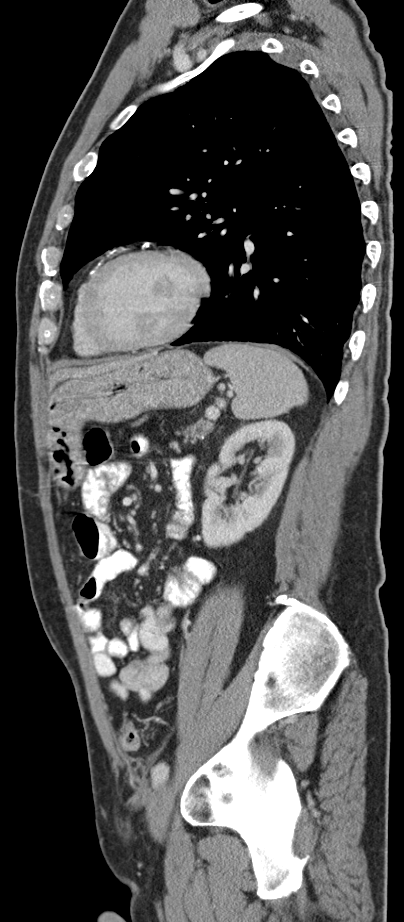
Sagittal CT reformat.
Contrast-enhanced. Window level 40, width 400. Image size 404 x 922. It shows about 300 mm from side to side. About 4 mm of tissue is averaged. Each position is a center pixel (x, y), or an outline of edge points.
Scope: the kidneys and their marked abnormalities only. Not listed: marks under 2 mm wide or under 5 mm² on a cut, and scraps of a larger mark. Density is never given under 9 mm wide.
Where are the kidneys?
Left kidney tissue: outline (257, 421) (282, 422) (288, 426) (288, 428) (293, 434) (294, 454) (289, 464) (289, 470) (284, 485) (281, 489) (280, 495) (276, 503) (272, 507) (265, 519) (259, 525) (247, 532) (243, 539) (231, 543) (209, 545) (202, 539) (201, 527) (202, 506) (208, 498) (208, 496) (204, 489) (206, 478) (211, 468) (219, 463) (221, 449) (228, 438) (242, 427).
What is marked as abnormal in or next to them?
No focal abnormality is marked in the left kidney on this image.